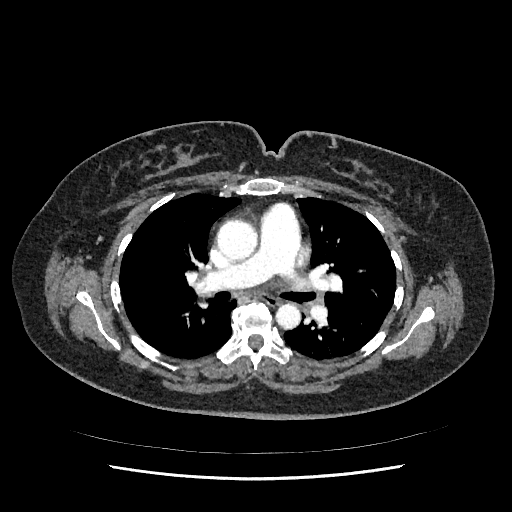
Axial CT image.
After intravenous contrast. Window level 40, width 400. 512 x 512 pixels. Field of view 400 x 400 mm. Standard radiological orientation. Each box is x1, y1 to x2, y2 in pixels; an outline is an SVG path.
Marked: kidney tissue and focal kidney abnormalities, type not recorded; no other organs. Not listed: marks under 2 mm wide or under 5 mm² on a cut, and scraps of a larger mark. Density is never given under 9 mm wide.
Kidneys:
No kidney is on this slice, which lies roughly 13 cm above the level of the kidneys.